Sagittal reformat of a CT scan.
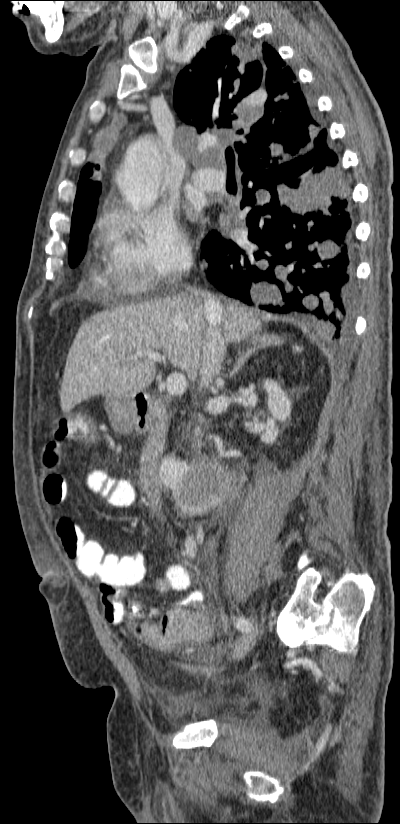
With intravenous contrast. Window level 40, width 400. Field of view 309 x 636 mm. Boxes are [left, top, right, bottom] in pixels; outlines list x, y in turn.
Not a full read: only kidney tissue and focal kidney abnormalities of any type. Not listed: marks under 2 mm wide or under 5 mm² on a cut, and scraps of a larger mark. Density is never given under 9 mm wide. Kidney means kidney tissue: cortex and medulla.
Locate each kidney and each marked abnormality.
Right kidney tissue: in two parts, outline [166, 457, 180, 457, 184, 461, 192, 461, 194, 464, 189, 467, 189, 469, 186, 473, 182, 473, 172, 479, 166, 479, 165, 480, 167, 484, 163, 484, 160, 481, 159, 472] and outline [268, 379, 277, 381, 290, 398, 290, 403, 292, 405, 292, 410, 290, 413, 290, 416, 286, 420, 277, 420, 268, 408, 267, 403, 268, 396, 265, 387, 265, 383].
- 66 by 45 mm focal lesion of the right kidney, outline [196, 459, 206, 459, 216, 465, 224, 465, 236, 471, 242, 471, 245, 474, 248, 480, 243, 483, 243, 486, 240, 488, 244, 492, 241, 492, 240, 494, 236, 495, 244, 499, 235, 506, 240, 509, 237, 509, 235, 511, 215, 511, 213, 513, 207, 513, 205, 515, 200, 515, 198, 517, 177, 519, 175, 514, 177, 512, 175, 506, 178, 501, 173, 498, 175, 492, 167, 486, 162, 485, 166, 483, 166, 478, 172, 478, 178, 474, 186, 472, 189, 465, 191, 465, 193, 461].